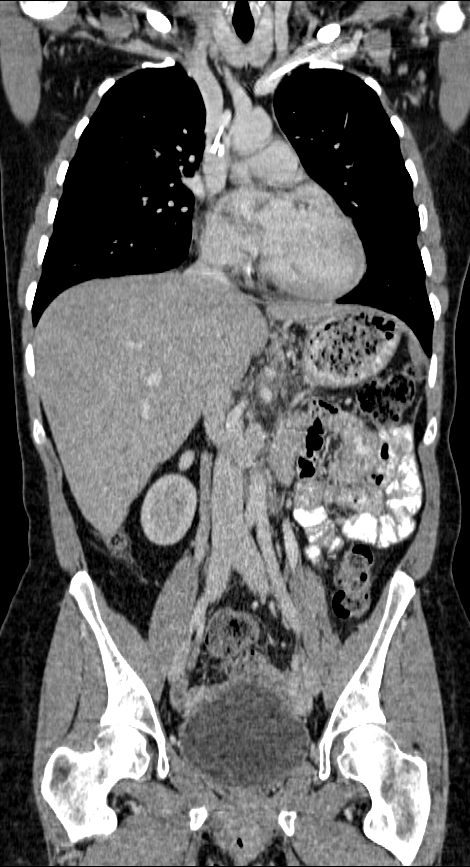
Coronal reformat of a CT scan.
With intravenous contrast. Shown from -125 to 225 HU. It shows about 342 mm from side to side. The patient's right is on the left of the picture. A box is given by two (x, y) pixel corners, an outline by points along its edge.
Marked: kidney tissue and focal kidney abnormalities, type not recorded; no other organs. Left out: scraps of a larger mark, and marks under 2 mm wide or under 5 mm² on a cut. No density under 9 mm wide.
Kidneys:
The right renal parenchyma is at (138, 473)-(199, 547). No left kidney on this image.
The right kidney shows no marked focal lesion here.